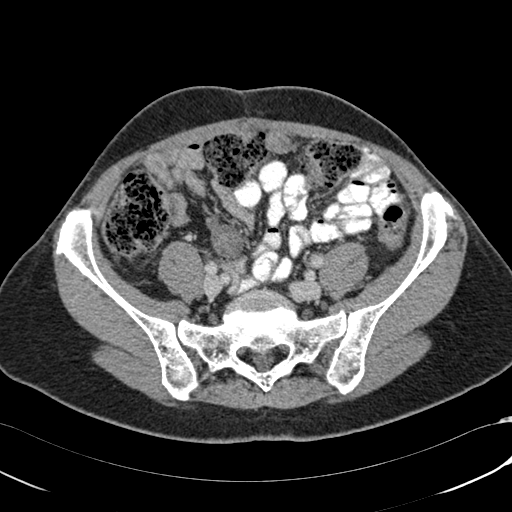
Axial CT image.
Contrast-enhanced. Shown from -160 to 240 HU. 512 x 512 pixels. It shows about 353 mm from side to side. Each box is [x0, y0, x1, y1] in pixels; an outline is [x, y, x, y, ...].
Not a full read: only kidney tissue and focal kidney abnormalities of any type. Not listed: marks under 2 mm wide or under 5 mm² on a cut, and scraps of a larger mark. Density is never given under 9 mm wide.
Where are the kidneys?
No kidney is on this slice, which lies roughly 6 cm below the level of the kidneys.
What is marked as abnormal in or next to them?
None.